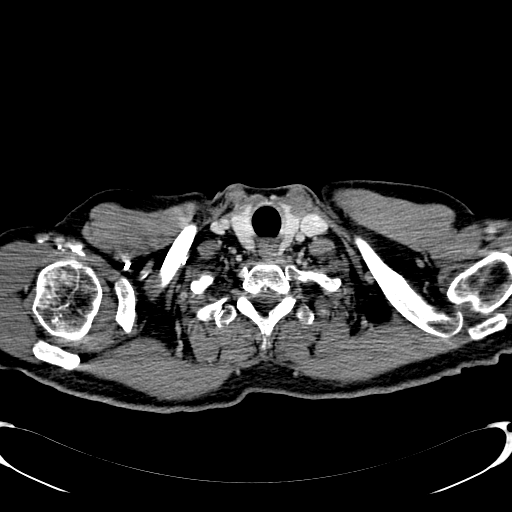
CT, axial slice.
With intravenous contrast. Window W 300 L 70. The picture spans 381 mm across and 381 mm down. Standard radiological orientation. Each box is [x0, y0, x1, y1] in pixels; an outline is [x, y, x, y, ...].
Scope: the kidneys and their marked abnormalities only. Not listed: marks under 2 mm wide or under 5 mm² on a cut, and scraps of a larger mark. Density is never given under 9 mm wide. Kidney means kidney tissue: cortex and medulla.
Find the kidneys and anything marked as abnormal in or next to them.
This slice is roughly 28 cm above the level of the kidneys and shows no kidney.